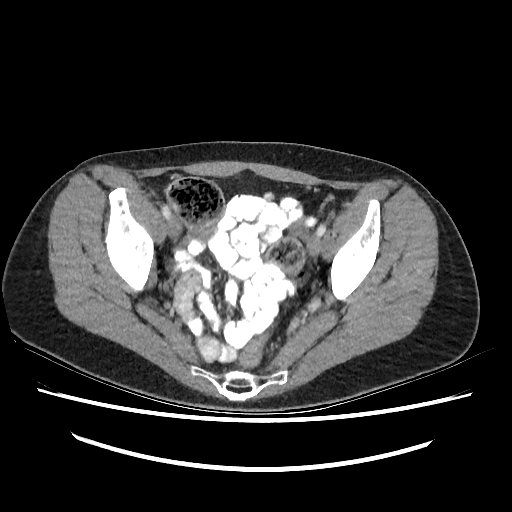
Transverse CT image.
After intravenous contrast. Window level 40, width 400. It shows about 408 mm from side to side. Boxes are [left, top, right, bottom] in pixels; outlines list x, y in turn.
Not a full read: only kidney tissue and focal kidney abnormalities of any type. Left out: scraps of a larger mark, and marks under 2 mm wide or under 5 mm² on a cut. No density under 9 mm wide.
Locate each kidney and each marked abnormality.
This slice is roughly 15 cm below the level of the kidneys and shows no kidney.